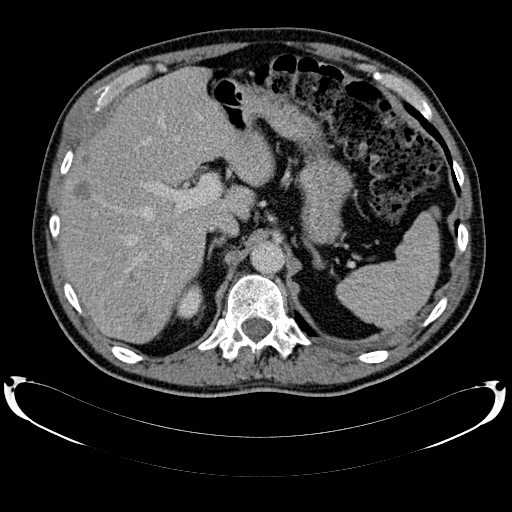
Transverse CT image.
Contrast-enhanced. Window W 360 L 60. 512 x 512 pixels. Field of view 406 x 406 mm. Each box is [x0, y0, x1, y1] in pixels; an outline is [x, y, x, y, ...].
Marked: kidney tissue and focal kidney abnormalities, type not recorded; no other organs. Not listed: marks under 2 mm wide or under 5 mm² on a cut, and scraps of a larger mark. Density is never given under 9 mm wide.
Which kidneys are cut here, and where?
Right kidney tissue: outline [194, 287, 197, 287, 201, 293, 201, 306, 198, 312, 193, 317, 185, 319, 181, 317, 178, 313, 177, 310, 178, 303, 181, 296, 187, 290], cut through its upper pole. The left kidney is not seen on this cut.
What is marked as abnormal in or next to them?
The right kidney shows no marked focal lesion here.